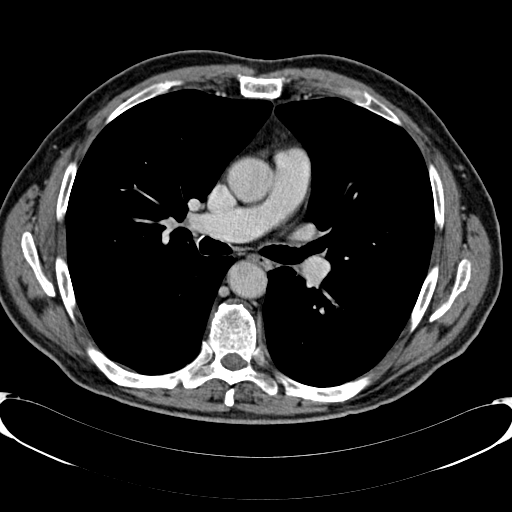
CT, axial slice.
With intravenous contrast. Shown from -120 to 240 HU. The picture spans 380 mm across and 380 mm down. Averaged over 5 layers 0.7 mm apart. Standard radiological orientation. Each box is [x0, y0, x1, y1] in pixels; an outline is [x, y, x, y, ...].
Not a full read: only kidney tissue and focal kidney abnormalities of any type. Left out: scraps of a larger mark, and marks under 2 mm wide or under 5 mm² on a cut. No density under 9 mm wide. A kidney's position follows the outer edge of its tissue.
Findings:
This slice is roughly 15 cm above the level of the kidneys and shows no kidney.